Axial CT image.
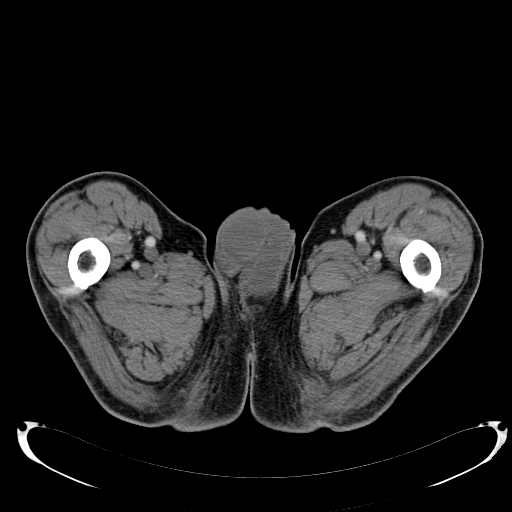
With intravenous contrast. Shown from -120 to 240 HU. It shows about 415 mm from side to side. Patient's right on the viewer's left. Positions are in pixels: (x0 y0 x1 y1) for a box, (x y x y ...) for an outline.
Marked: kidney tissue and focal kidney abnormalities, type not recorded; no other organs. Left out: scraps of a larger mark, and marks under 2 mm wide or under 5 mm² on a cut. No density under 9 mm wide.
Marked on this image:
No kidney is on this slice, which lies about 26 cm below the level of the kidneys.